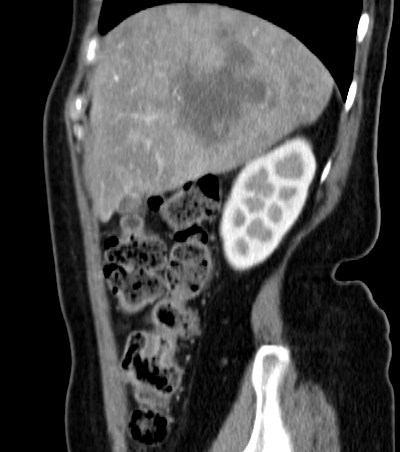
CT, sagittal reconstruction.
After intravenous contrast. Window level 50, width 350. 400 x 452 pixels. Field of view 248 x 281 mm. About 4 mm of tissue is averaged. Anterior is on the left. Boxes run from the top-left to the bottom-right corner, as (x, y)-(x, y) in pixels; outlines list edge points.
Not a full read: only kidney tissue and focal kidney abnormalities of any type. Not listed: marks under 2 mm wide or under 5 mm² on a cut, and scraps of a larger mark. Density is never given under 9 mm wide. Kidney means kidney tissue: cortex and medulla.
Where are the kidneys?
Right kidney tissue: outline (295, 136) (302, 137) (310, 145) (313, 156) (316, 160) (316, 167) (314, 171) (315, 174) (309, 187) (305, 204) (296, 218) (294, 224) (285, 233) (281, 241) (268, 258) (263, 262) (248, 269) (242, 271) (236, 270) (227, 261) (220, 234) (221, 218) (224, 211) (224, 206) (228, 200) (232, 187) (240, 172) (250, 162) (265, 155).
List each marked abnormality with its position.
No lesion is recorded in the right kidney on this cut.